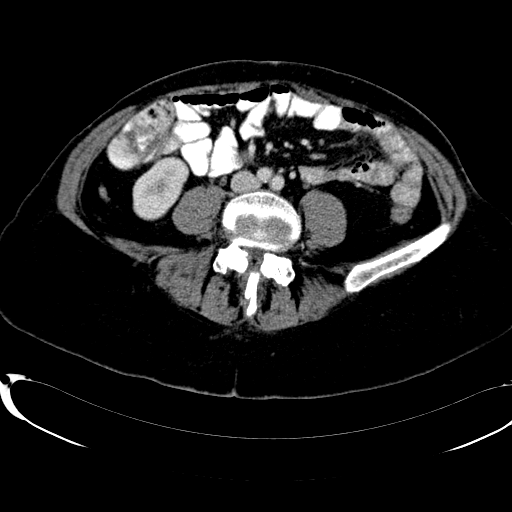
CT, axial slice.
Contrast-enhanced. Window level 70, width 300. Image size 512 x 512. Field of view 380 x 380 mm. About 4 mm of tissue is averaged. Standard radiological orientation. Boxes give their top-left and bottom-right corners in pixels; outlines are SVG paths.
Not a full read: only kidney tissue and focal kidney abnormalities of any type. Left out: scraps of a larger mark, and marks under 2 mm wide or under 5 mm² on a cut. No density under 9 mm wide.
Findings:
Right kidney tissue: outline M171 158L181 160L187 168V177L185 182L183 183L181 193L179 194L175 202L172 204V206L168 208L167 212L162 217L156 218L155 220H147L146 218L140 217L136 212L135 199L133 198V189L135 188L137 179L141 175L149 171L160 160Z; the slice crosses its lower third. No left kidney on this image.
No lesion is recorded in the right kidney on this cut.